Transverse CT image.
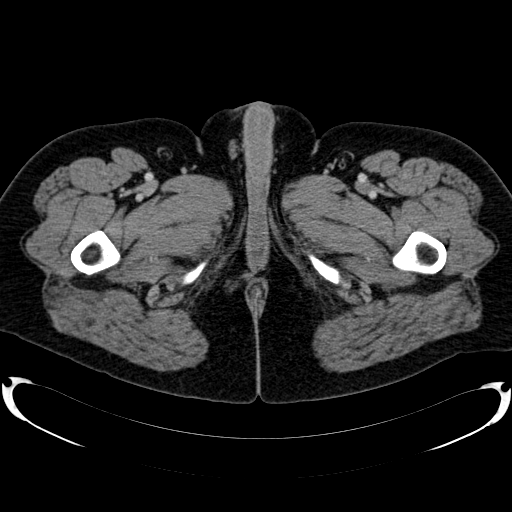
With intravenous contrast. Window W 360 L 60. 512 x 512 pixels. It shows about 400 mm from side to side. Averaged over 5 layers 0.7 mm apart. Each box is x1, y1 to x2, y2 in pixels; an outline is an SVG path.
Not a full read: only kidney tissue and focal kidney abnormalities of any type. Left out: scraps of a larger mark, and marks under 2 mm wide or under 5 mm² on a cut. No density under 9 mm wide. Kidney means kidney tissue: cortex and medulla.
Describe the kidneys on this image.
The slice lies below the level of the kidneys, by roughly 26 cm; no kidney tissue is cut.